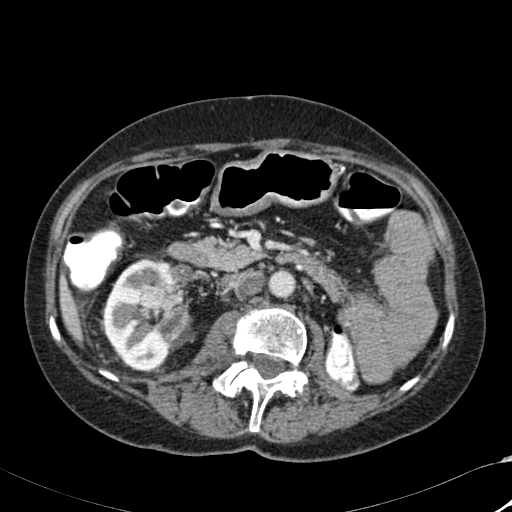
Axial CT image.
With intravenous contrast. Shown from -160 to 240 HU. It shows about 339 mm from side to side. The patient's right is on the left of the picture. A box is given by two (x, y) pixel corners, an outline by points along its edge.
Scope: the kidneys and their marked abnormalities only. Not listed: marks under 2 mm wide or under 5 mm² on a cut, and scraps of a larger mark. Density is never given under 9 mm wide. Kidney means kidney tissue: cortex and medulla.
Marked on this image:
Right kidney (101, 258)-(197, 372), at the level of its middle third. The left kidney is absent.